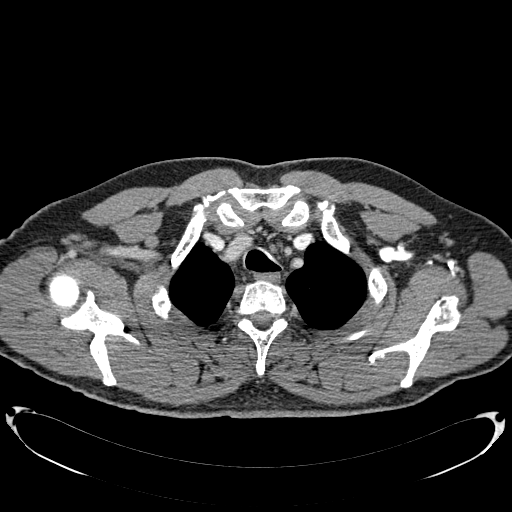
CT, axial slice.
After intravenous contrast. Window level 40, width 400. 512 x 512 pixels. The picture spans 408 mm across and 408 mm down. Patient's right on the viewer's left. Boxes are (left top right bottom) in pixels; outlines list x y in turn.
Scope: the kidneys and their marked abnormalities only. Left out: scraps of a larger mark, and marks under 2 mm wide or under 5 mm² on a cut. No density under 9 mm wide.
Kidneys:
The slice lies above the level of the kidneys, by roughly 28 cm; no kidney tissue is cut.